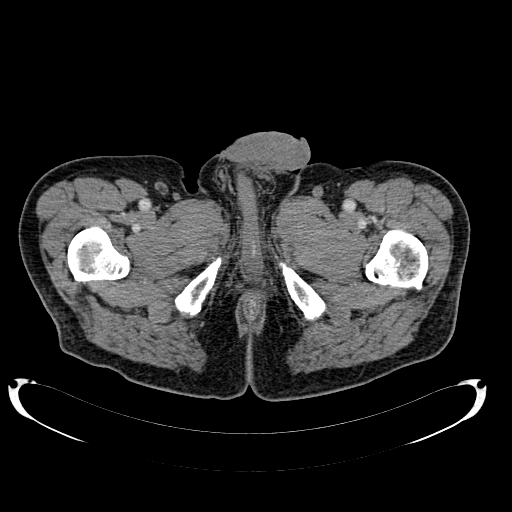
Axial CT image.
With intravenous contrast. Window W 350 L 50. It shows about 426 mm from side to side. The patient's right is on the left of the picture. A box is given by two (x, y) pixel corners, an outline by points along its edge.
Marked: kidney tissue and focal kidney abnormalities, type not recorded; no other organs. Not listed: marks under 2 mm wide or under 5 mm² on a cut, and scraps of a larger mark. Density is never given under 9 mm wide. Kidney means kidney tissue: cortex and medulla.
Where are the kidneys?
No kidney is on this slice, which lies about 23 cm below the level of the kidneys.
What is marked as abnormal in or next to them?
None.